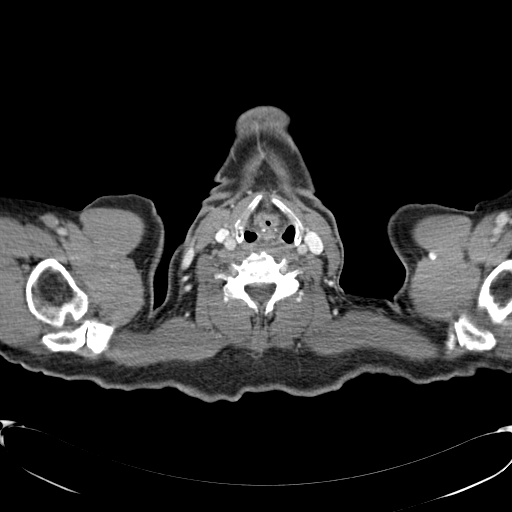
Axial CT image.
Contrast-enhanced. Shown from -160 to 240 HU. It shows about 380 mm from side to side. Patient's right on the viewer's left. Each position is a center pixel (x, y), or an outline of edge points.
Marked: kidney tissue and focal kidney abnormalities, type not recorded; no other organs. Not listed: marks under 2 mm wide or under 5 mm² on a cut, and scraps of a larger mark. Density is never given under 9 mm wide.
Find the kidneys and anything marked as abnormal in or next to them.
The slice lies above the level of the kidney, by roughly 30 cm; no kidney tissue is cut.